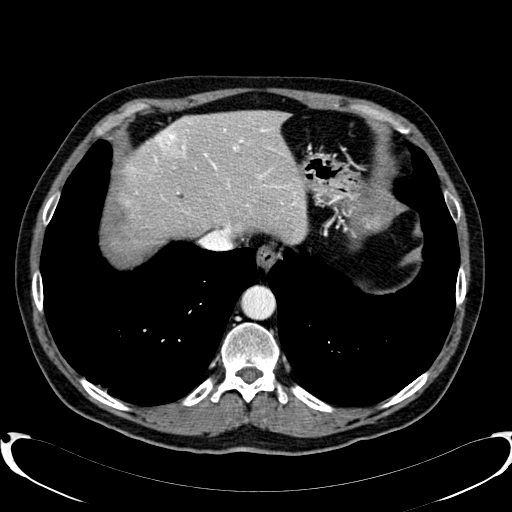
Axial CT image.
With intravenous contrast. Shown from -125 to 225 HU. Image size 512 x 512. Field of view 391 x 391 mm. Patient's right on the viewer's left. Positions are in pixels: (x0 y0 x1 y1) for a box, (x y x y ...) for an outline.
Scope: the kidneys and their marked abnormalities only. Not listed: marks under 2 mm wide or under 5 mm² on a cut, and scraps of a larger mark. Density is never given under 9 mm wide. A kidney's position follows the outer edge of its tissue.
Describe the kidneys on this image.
This slice is about 7 cm above the level of the kidney and shows no kidney.